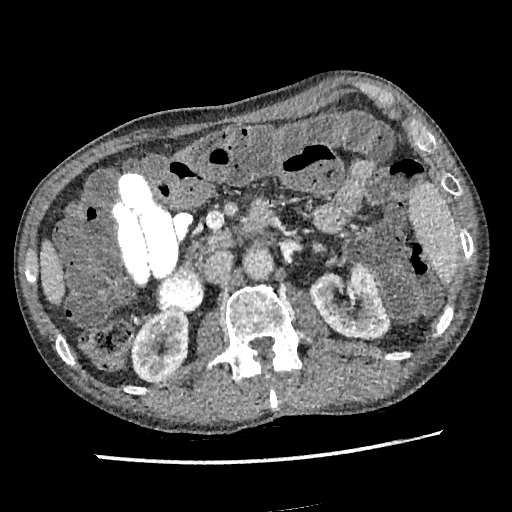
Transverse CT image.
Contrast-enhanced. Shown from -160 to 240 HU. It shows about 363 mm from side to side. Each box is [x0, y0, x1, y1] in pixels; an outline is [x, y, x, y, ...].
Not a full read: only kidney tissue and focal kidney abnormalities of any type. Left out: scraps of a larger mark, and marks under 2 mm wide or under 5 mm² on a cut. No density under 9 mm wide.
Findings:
Right kidney [130, 308, 190, 383], at the level of its lower third. The left renal parenchyma is at [308, 265, 391, 341]; the slice crosses its upper third.
Abnormality of the right kidney, at [150, 338, 170, 358]; only its edge is cut here.
No abnormality is recorded in the left kidney on this cut.